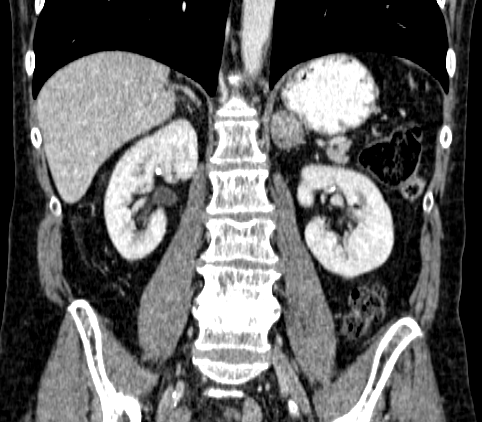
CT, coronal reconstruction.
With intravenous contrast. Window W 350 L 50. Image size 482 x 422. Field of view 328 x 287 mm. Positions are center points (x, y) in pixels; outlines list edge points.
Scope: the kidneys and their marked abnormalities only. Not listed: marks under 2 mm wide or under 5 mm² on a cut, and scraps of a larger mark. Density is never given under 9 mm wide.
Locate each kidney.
Right kidney tissue: outline (183, 120) (187, 121) (195, 132) (197, 137) (199, 161) (193, 172) (187, 177) (183, 177) (176, 172) (173, 166) (167, 166) (163, 163) (158, 163) (153, 169) (153, 171) (155, 173) (154, 180) (151, 183) (143, 186) (135, 194) (131, 196) (131, 201) (129, 204) (129, 206) (131, 208) (131, 221) (135, 223) (135, 226) (138, 229) (140, 230) (147, 227) (152, 212) (160, 208) (163, 210) (165, 217) (167, 219) (165, 224) (165, 232) (162, 241) (158, 247) (139, 260) (127, 260) (111, 242) (108, 232) (108, 224) (104, 216) (105, 197) (107, 193) (107, 185) (109, 179) (112, 176) (115, 164) (140, 139) (144, 139) (152, 135) (173, 121). Left kidney tissue: outline (309, 166) (329, 166) (331, 168) (347, 168) (349, 172) (358, 172) (360, 174) (365, 174) (377, 185) (381, 192) (382, 198) (392, 216) (393, 223) (393, 247) (389, 256) (383, 261) (377, 269) (372, 269) (354, 278) (342, 278) (326, 269) (306, 244) (306, 227) (316, 217) (323, 219) (324, 222) (329, 226) (329, 228) (336, 232) (339, 238) (338, 244) (345, 252) (347, 250) (347, 243) (355, 231) (356, 226) (359, 223) (356, 216) (358, 207) (356, 205) (348, 205) (347, 197) (344, 194) (342, 194) (338, 187) (323, 188) (315, 196) (314, 205) (301, 205) (298, 196) (298, 185) (301, 179) (301, 173) (304, 171) (304, 168) (307, 168).
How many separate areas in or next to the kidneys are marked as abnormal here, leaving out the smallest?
None.
No focal abnormality is marked in either kidney on this image.